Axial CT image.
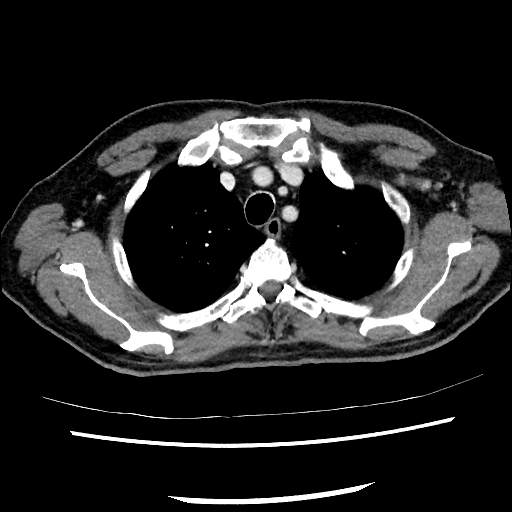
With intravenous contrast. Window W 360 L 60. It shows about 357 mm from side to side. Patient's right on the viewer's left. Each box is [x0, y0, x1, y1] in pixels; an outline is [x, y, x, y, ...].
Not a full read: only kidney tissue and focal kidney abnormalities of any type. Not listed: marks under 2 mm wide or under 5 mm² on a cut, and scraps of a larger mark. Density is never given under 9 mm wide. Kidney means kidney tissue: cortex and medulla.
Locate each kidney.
This slice is roughly 21 cm above the level of the kidneys and shows no kidney.
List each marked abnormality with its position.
None.